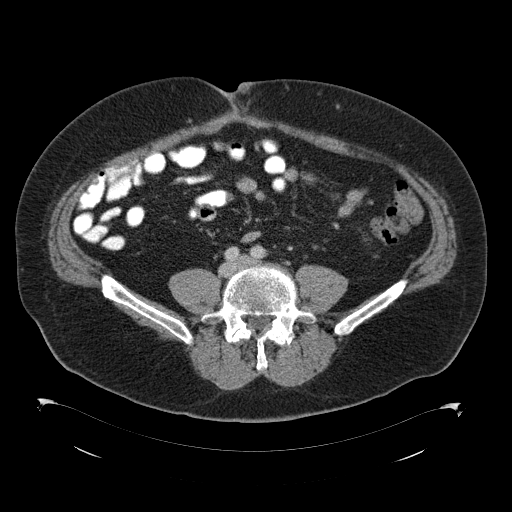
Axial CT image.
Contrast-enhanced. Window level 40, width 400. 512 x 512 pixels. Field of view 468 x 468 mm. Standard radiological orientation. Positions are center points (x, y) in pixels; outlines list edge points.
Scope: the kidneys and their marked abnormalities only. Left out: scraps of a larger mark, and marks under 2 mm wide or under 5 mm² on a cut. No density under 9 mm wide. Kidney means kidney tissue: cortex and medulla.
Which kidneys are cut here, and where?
The slice lies below the level of the kidneys, by roughly 6 cm; no kidney tissue is cut.
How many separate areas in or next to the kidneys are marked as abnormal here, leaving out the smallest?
None.